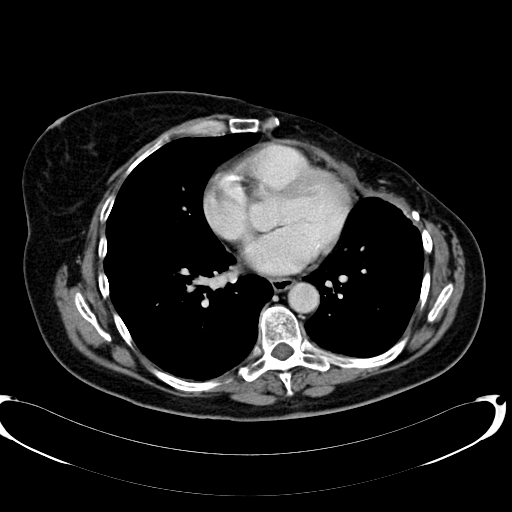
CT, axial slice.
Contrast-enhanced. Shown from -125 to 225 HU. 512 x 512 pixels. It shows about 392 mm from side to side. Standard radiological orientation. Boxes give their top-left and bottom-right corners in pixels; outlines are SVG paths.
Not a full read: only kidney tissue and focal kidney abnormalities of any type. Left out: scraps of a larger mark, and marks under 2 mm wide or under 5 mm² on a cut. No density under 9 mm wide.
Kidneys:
The slice lies above the level of the kidneys, by roughly 10 cm; no kidney tissue is cut.